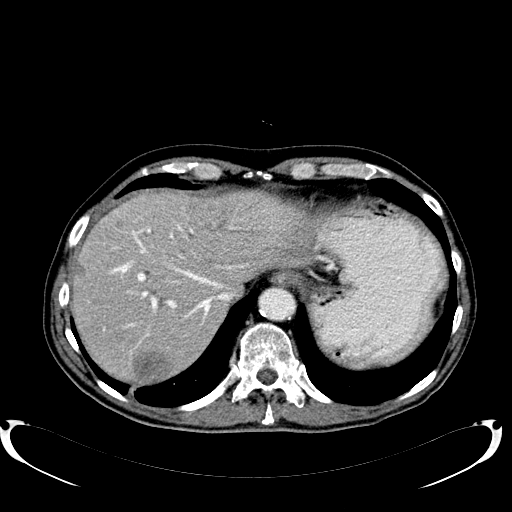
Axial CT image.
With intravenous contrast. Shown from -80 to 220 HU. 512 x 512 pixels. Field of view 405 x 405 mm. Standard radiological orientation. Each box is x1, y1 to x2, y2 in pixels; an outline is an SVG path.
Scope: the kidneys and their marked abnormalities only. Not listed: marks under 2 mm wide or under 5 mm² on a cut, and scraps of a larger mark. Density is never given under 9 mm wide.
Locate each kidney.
No kidney is on this slice, which lies about 6 cm above the level of the kidney.
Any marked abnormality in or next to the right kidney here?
No.
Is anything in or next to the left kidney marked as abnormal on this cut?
No.